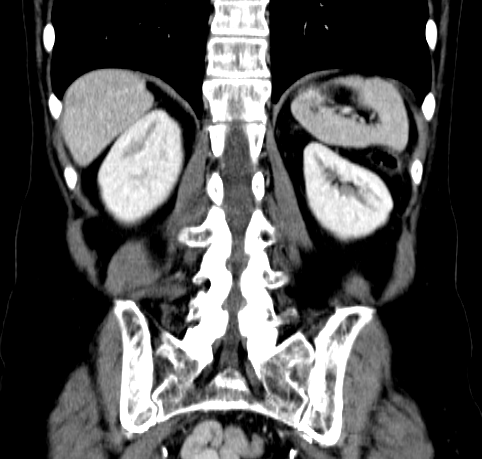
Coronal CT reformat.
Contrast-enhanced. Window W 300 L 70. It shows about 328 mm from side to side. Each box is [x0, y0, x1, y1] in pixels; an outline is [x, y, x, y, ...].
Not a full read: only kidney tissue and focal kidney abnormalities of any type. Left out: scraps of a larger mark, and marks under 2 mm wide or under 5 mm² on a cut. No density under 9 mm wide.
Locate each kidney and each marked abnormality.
Right kidney tissue: outline [156, 108, 164, 109, 170, 117, 176, 122, 180, 130, 182, 144, 185, 154, 183, 157, 183, 165, 180, 171, 179, 180, 169, 198, 160, 204, 151, 213, 136, 223, 123, 223, 113, 214, 105, 204, 98, 183, 99, 169, 108, 151, 119, 137, 135, 122]. Left kidney tissue: outline [311, 141, 318, 141, 341, 157, 359, 166, 367, 168, 371, 172, 379, 176, 386, 186, 393, 202, 393, 207, 388, 213, 385, 224, 383, 226, 355, 238, 343, 238, 324, 229, 323, 225, 313, 212, 310, 205, 307, 194, 307, 184, 304, 174, 304, 151].
No focal abnormality is marked in either kidney on this image.